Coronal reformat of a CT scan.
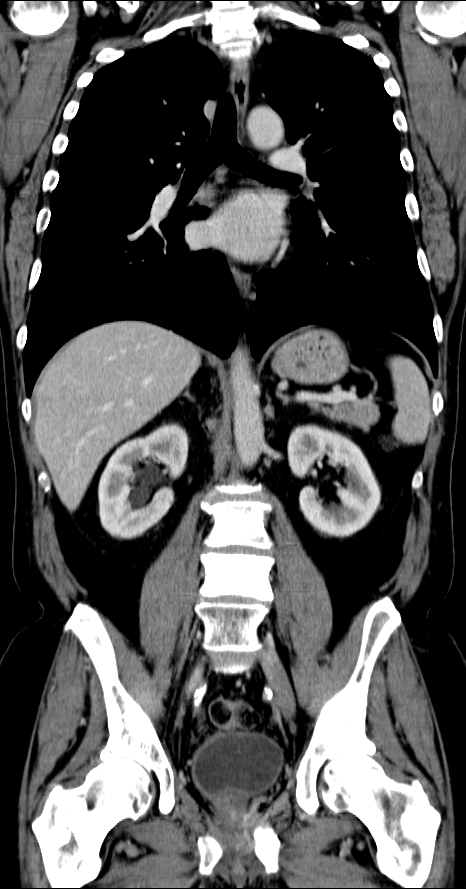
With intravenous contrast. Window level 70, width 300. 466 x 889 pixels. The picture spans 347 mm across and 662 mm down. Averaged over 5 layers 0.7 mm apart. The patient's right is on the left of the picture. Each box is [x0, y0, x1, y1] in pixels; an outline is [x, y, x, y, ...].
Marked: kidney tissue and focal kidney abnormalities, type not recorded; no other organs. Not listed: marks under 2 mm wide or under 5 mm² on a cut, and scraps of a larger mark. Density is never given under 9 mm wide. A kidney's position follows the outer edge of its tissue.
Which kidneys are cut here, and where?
Right kidney tissue: [97, 423, 190, 541]. Left kidney [286, 424, 382, 539].
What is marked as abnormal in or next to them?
No focal lesion is recorded in either kidney on this cut.